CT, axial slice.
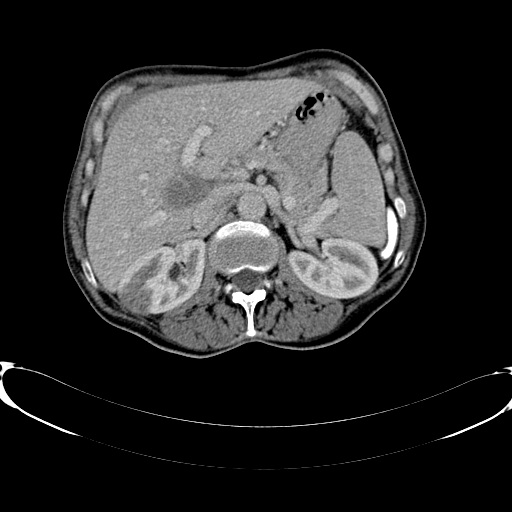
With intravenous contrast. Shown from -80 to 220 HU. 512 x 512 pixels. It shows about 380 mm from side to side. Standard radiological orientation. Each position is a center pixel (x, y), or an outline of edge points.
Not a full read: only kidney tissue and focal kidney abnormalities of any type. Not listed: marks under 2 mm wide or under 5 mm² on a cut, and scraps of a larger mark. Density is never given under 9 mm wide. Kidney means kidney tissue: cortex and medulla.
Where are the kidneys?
Right kidney tissue: outline (190, 238) (201, 239) (205, 244) (205, 268) (198, 291) (186, 303) (164, 313) (151, 315) (150, 314) (153, 297) (153, 292) (151, 289) (138, 288) (120, 292) (122, 279) (126, 270) (139, 257) (155, 248) (174, 248). Left kidney tissue: outline (327, 238) (339, 238) (344, 240) (342, 240) (342, 241) (356, 243) (368, 249) (375, 256) (377, 268) (379, 269) (379, 276) (377, 277) (377, 282) (371, 291) (367, 292) (364, 295) (358, 296) (357, 298) (352, 299) (329, 299) (325, 296) (315, 294) (308, 287) (300, 282) (294, 270) (292, 269) (291, 260) (288, 256) (288, 252) (292, 249) (298, 249) (299, 251) (311, 253) (319, 260) (321, 258) (321, 257) (319, 256) (319, 253) (321, 252) (321, 243) (323, 240) (326, 240).
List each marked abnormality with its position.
The right kidney has a lesion of 28 x 24 mm, posterolateral part, at center (135, 302); about 60 HU inside, darker than the nearby kidney tissue (about 130 HU).
No lesion is recorded in the left kidney on this cut.